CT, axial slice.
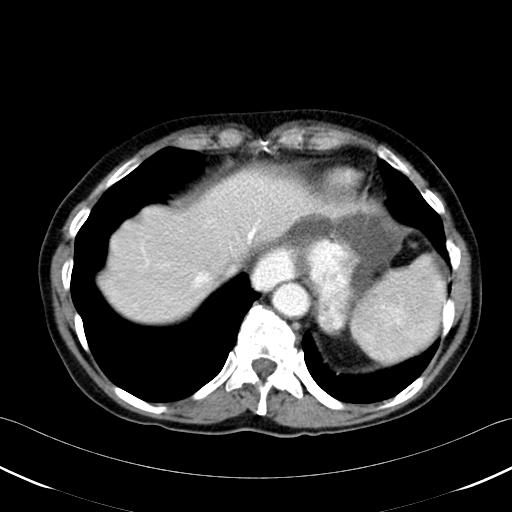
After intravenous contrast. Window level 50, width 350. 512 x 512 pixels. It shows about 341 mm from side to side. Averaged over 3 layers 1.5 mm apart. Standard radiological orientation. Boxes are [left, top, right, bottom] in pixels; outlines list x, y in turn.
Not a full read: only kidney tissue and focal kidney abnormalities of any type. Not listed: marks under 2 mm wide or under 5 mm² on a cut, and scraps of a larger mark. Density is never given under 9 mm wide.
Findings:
This slice is less than 3 cm above the level of the kidneys and shows no kidney.